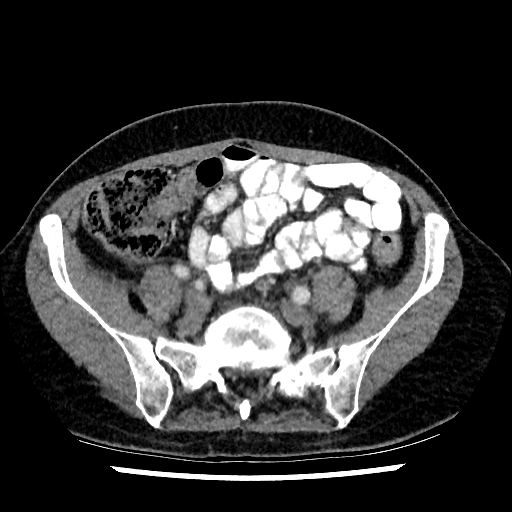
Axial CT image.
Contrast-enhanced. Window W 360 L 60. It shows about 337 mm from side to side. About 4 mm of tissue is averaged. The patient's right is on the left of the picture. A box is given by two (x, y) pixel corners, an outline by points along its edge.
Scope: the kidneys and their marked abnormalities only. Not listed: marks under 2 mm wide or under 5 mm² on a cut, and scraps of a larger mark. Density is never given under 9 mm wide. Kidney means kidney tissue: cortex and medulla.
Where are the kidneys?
The slice lies below the level of the kidneys, by about 7 cm; no kidney tissue is cut.
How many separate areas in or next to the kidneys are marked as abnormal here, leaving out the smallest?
None.